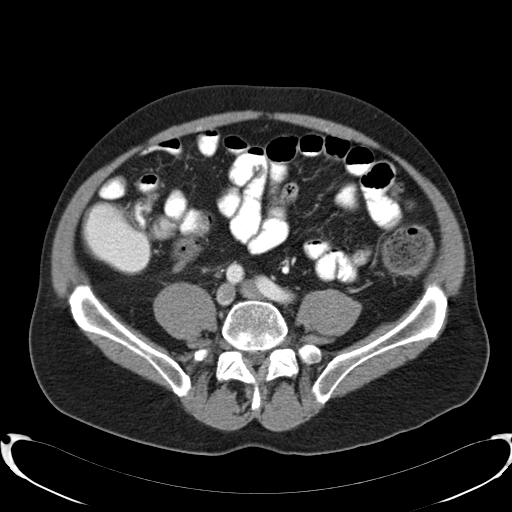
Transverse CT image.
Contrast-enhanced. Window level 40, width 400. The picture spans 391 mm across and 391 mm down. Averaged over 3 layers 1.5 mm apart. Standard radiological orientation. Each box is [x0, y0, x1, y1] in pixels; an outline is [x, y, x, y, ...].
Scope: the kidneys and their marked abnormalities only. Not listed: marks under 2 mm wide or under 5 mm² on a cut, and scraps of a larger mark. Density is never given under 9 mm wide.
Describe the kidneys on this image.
The slice lies below the level of the kidney, by about 3 cm; no kidney tissue is cut.